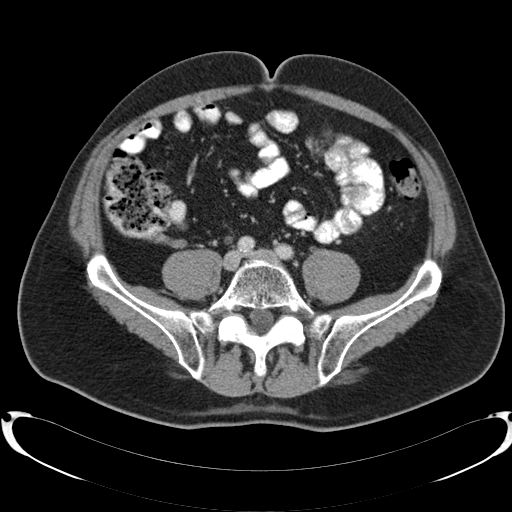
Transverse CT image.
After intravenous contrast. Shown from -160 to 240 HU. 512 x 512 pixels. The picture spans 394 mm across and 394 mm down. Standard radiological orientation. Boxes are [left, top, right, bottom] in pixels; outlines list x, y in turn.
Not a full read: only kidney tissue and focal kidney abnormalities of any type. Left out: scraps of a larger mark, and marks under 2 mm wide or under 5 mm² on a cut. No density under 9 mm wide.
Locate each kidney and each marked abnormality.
The slice lies below the level of the kidneys, by roughly 5 cm; no kidney tissue is cut.